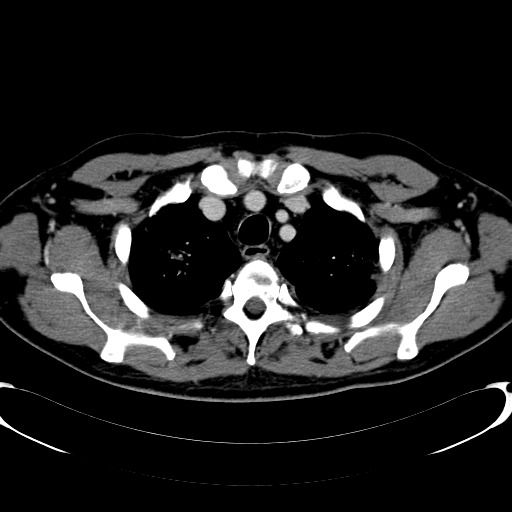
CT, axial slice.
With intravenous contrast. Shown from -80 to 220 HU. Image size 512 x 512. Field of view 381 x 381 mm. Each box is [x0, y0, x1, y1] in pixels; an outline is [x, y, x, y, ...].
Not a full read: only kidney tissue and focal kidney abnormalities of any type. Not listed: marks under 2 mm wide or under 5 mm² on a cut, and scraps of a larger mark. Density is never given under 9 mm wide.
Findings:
This slice is roughly 20 cm above the level of the kidneys and shows no kidney.